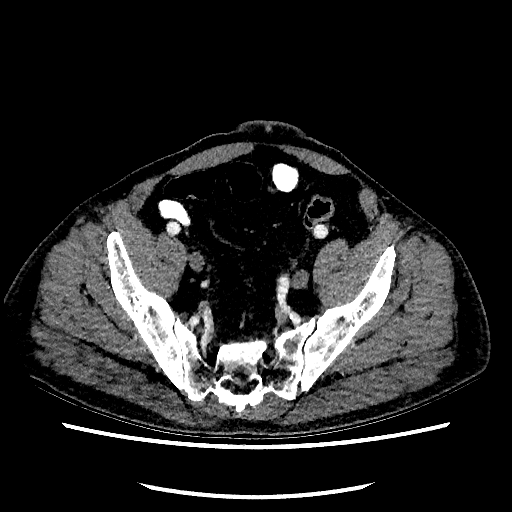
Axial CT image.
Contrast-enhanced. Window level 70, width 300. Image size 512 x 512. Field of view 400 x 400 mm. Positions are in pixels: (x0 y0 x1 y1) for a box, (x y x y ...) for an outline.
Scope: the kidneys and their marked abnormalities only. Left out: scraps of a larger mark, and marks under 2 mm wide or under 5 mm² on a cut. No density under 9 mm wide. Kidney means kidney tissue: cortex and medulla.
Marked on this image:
This slice is roughly 12 cm below the level of the kidneys and shows no kidney.